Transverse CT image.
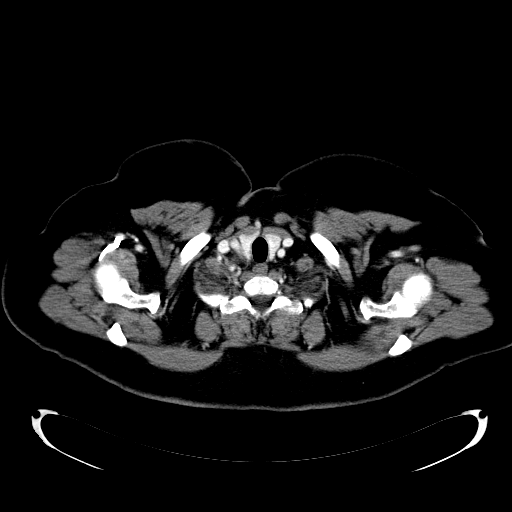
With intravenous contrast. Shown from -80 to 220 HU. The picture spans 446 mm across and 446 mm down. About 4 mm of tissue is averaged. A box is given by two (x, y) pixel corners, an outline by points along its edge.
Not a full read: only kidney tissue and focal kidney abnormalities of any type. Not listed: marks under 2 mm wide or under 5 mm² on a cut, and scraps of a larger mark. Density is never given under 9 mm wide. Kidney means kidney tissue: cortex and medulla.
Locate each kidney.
This slice is roughly 26 cm above the level of the kidneys and shows no kidney.
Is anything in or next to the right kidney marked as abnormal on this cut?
No.
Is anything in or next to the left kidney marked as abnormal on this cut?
No.